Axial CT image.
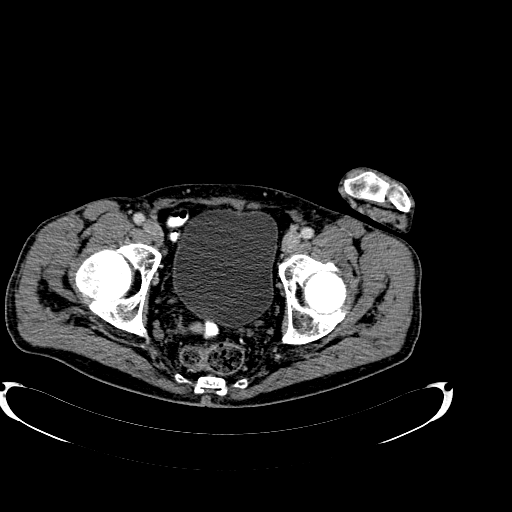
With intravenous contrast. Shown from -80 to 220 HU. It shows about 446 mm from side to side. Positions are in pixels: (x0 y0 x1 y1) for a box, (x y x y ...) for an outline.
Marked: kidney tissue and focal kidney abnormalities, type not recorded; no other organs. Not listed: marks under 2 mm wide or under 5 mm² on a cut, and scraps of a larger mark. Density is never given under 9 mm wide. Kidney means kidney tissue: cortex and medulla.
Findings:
No kidney is on this slice, which lies roughly 15 cm below the level of the kidneys.